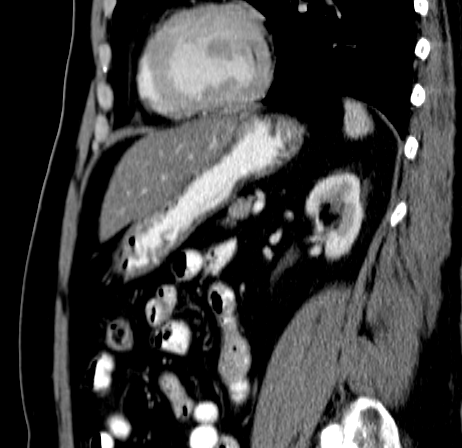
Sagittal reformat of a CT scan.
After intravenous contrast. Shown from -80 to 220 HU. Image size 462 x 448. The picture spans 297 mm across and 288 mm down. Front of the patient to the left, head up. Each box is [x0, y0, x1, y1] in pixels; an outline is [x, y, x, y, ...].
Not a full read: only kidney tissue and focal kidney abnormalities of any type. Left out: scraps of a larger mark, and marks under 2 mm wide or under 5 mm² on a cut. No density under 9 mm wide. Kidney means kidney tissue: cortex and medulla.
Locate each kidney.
The left renal parenchyma is at [304, 171, 364, 261].
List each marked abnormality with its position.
No focal abnormality is marked in the left kidney on this image.